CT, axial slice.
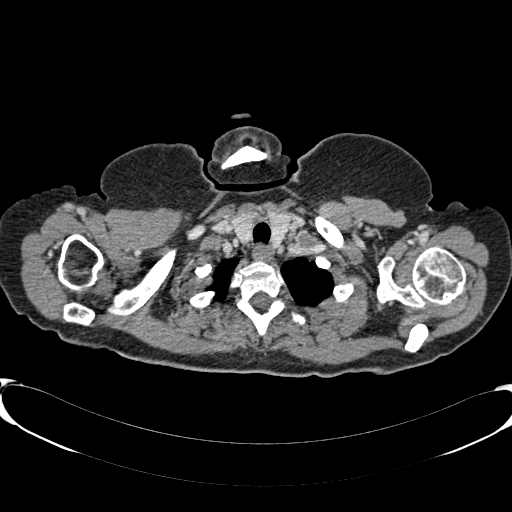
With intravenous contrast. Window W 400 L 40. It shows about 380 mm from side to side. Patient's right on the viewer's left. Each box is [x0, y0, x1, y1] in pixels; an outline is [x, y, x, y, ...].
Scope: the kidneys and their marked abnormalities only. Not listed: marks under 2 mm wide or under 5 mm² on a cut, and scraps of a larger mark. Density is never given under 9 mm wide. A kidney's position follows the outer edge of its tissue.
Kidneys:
No kidney is on this slice, which lies roughly 19 cm above the level of the kidneys.